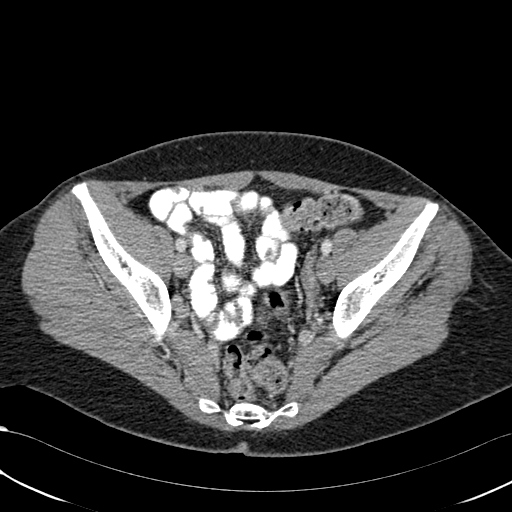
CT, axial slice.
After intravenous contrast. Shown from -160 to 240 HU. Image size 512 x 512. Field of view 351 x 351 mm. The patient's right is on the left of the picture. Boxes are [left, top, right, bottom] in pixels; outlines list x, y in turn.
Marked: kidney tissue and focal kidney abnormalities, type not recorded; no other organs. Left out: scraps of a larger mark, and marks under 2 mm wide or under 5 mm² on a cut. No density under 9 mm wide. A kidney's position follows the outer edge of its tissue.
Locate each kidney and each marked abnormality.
This slice is about 12 cm below the level of the kidneys and shows no kidney.